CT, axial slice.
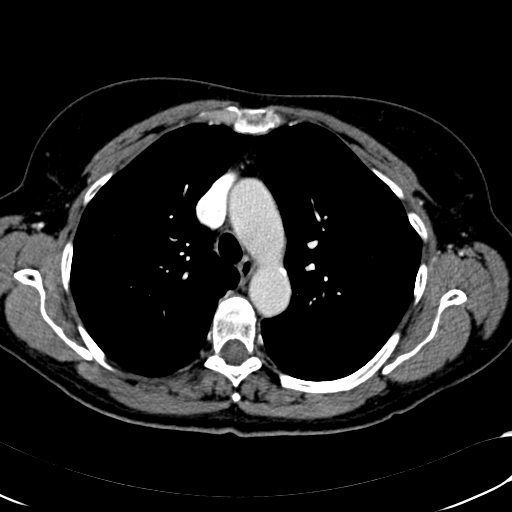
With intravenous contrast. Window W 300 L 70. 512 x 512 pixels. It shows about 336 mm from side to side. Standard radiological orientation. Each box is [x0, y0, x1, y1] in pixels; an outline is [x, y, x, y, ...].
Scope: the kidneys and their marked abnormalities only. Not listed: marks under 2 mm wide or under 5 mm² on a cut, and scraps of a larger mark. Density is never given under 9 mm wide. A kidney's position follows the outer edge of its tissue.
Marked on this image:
No kidney is on this slice, which lies about 18 cm above the level of the kidneys.